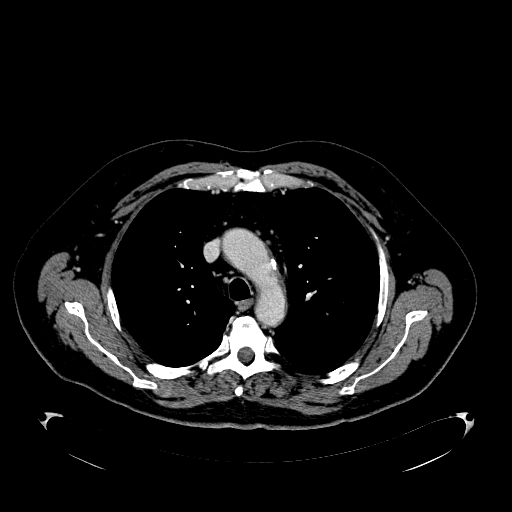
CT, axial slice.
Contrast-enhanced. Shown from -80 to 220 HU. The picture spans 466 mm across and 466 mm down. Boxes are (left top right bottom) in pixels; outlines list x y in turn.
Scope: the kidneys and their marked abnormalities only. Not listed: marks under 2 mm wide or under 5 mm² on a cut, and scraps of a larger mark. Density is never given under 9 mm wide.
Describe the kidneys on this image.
The slice lies above the level of the kidneys, by roughly 23 cm; no kidney tissue is cut.